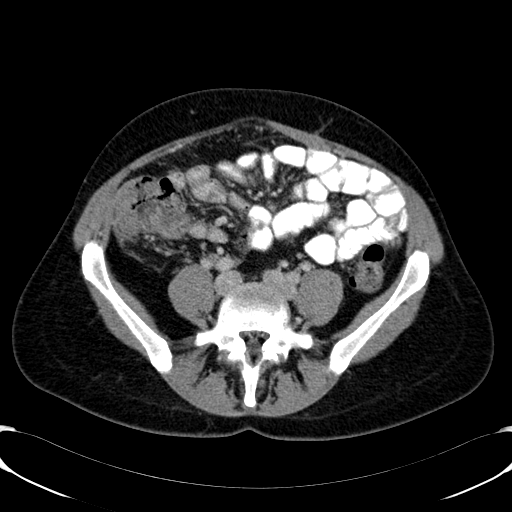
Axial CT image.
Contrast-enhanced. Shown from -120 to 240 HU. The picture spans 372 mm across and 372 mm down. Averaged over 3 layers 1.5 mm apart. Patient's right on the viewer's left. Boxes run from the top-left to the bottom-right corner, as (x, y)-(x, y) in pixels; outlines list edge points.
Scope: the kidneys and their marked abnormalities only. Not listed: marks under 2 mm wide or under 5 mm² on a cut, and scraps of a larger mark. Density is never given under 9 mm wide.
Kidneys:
No kidney is on this slice, which lies about 3 cm below the level of the kidneys.